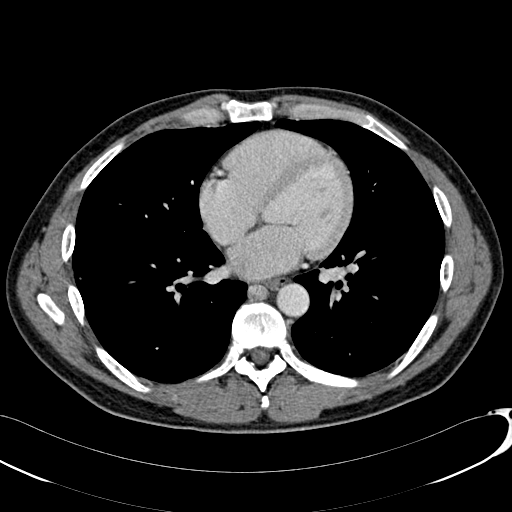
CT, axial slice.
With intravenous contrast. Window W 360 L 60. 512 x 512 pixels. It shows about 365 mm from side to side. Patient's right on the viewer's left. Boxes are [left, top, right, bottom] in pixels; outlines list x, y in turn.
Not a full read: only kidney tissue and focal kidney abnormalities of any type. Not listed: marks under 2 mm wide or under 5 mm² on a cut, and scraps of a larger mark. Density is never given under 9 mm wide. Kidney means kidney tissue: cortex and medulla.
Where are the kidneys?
No kidney is on this slice, which lies roughly 11 cm above the level of the kidneys.
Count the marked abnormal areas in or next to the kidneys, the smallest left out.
None.